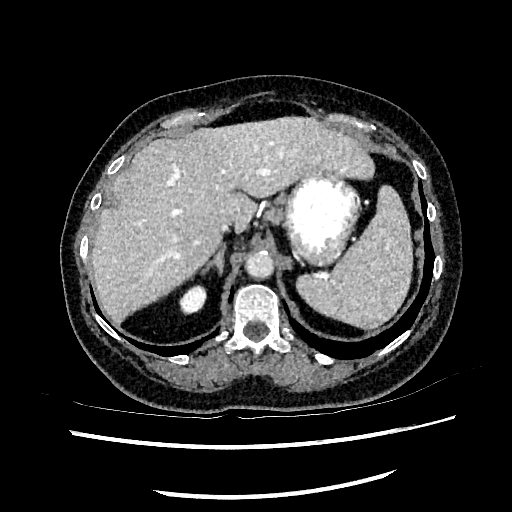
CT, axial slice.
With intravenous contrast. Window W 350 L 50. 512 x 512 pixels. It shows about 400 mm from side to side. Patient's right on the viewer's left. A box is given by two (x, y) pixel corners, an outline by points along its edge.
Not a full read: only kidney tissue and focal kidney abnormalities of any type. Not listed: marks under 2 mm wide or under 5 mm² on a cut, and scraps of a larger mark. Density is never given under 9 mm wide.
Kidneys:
Right kidney (177, 286)-(207, 315); the slice crosses its upper pole. No left kidney on this image.
The right kidney shows no marked abnormality here.